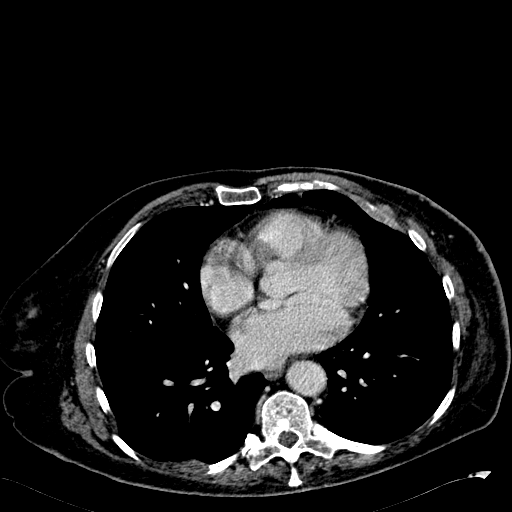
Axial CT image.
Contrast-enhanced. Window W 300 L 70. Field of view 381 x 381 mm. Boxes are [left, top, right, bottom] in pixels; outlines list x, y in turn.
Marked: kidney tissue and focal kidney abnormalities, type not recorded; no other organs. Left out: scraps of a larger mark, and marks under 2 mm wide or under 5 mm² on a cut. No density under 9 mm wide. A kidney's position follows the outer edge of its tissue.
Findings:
This slice is roughly 6 cm above the level of the kidneys and shows no kidney.